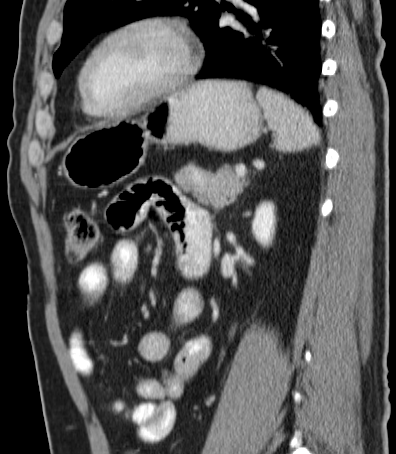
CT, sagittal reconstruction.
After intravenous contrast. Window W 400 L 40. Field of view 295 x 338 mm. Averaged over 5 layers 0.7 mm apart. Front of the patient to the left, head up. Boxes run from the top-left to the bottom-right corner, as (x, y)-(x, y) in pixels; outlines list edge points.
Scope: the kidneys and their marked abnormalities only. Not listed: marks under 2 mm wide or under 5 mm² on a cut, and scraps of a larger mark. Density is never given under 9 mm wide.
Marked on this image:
Left kidney tissue: (250, 199)-(278, 250).
No focal abnormality is marked in the left kidney on this image.